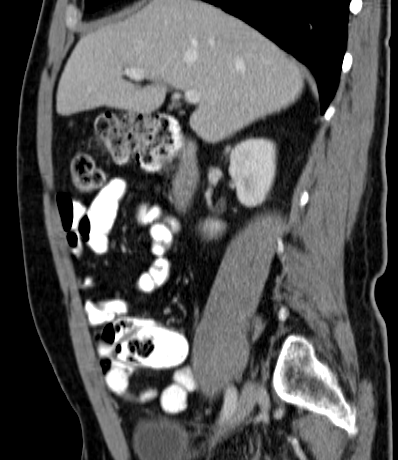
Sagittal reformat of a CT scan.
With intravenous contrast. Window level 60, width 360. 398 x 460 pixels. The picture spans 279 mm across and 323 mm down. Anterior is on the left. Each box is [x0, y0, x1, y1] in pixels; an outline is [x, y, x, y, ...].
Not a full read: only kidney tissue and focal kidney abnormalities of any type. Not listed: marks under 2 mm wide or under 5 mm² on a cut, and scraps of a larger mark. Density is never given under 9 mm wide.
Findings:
Right kidney tissue: in two parts, outline [212, 218, 215, 218, 223, 223, 223, 230, 220, 231, 216, 235, 207, 235, 203, 230, 203, 225, 206, 221] and outline [246, 139, 267, 139, 272, 141, 276, 147, 276, 162, 274, 164, 274, 175, 269, 192, 260, 205, 254, 207, 246, 207, 242, 205, 239, 201, 237, 197, 236, 188, 233, 184, 232, 177, 230, 175, 230, 155, 232, 150, 240, 142].
No focal abnormality is marked in the right kidney on this image.